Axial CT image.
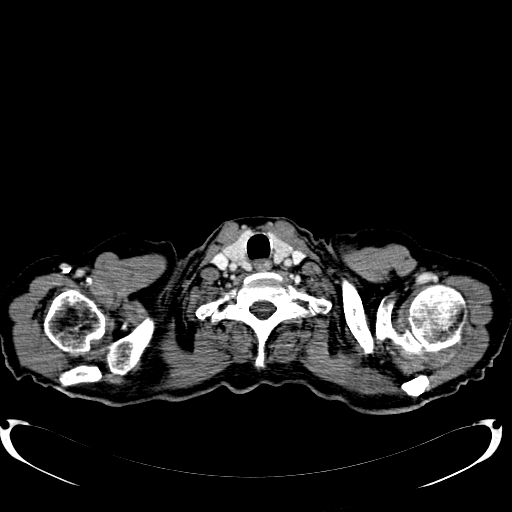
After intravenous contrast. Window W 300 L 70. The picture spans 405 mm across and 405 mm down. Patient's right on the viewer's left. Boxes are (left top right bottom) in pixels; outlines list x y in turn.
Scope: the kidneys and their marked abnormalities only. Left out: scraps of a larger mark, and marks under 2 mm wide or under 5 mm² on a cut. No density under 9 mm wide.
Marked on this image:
The slice lies above the level of the kidney, by roughly 30 cm; no kidney tissue is cut.